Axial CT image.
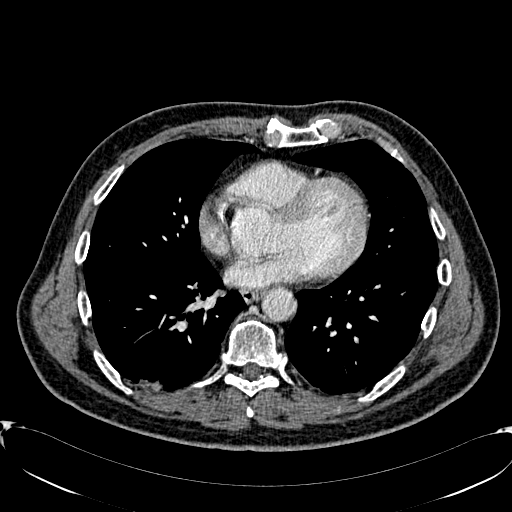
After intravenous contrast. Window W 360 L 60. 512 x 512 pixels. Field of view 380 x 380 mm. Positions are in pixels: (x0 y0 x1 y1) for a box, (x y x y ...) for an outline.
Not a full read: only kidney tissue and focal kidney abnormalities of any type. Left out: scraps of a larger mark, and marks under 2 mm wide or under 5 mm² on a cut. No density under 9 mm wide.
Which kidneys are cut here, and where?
No kidney is on this slice, which lies roughly 10 cm above the level of the kidney.
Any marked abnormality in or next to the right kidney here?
No.
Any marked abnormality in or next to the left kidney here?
No.